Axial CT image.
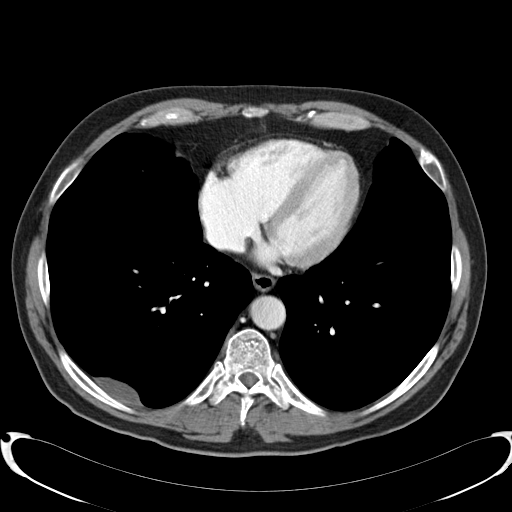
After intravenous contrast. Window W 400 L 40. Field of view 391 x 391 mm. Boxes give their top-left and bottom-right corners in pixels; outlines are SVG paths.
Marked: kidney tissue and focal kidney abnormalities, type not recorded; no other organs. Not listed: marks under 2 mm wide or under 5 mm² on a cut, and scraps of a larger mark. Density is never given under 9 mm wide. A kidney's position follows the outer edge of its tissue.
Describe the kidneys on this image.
The slice lies above the level of the kidney, by roughly 10 cm; no kidney tissue is cut.